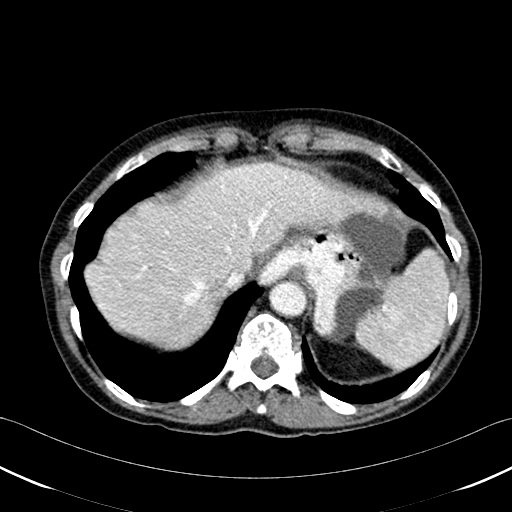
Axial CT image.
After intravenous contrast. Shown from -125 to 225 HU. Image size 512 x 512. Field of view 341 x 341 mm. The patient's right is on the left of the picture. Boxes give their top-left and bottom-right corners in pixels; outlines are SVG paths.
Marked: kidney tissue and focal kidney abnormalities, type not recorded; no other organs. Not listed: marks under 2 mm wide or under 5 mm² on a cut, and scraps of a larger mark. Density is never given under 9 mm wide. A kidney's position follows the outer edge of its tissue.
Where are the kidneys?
No kidney is on this slice, which lies less than 3 cm above the level of the kidneys.
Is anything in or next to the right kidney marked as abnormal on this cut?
No.
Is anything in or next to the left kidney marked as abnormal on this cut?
No.